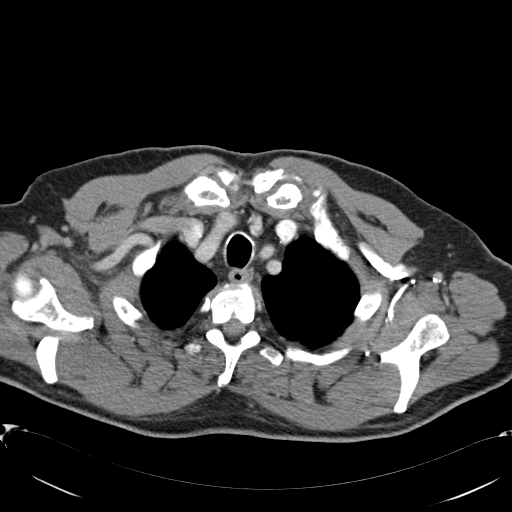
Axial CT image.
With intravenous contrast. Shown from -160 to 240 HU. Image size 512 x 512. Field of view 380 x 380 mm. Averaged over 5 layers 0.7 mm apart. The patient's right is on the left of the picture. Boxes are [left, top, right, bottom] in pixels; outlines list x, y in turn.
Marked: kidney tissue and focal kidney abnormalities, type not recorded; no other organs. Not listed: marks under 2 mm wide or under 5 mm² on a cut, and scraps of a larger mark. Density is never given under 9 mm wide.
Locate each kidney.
No kidney is on this slice, which lies about 26 cm above the level of the kidney.
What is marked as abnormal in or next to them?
None.